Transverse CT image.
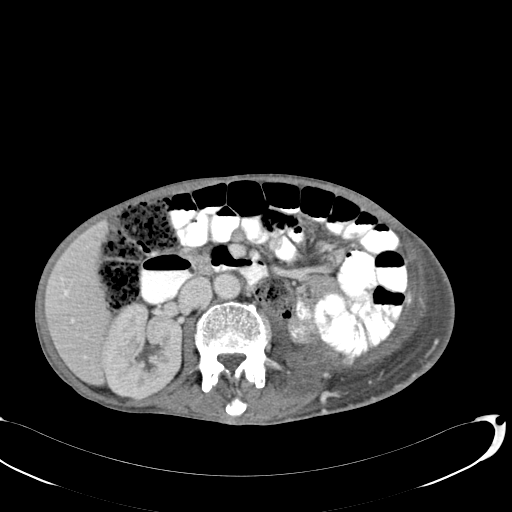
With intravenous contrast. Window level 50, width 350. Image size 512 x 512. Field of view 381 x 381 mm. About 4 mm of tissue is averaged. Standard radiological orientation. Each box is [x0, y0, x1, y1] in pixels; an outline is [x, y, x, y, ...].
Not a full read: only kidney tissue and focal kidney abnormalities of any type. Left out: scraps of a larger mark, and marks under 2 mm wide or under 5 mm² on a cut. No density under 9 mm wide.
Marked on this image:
Right kidney tissue: [101, 302, 184, 401]. The left kidney is absent.
No focal abnormality is recorded in the right kidney on this cut.